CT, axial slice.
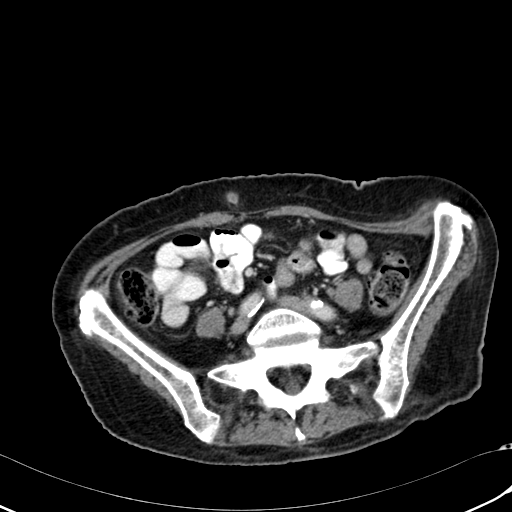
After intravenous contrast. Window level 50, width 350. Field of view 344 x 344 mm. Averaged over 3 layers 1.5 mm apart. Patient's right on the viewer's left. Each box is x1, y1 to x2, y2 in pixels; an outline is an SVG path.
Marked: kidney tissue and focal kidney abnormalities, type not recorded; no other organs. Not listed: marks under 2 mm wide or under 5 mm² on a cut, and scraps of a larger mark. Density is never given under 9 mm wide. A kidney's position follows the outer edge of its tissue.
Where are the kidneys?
No kidney is on this slice, which lies roughly 5 cm below the level of the kidneys.
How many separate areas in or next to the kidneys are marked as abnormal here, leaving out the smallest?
None.